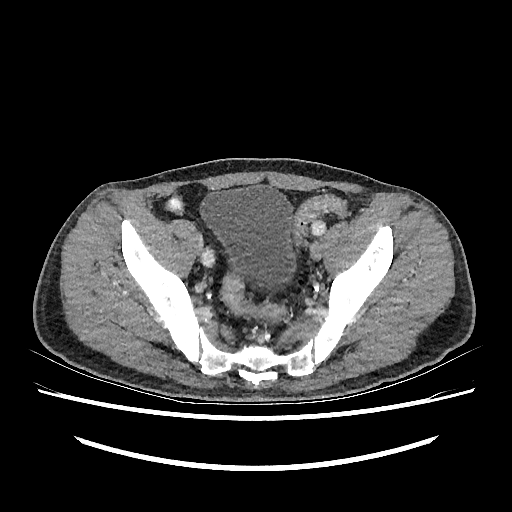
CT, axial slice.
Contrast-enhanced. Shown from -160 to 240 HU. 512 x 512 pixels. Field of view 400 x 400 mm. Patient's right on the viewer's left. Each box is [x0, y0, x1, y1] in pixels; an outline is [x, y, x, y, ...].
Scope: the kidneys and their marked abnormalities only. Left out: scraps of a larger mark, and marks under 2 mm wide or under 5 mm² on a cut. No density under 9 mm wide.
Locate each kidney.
This slice is about 12 cm below the level of the kidneys and shows no kidney.
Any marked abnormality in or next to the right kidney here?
No.
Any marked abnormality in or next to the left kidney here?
No.